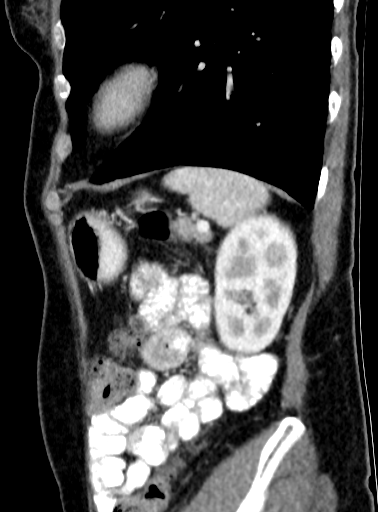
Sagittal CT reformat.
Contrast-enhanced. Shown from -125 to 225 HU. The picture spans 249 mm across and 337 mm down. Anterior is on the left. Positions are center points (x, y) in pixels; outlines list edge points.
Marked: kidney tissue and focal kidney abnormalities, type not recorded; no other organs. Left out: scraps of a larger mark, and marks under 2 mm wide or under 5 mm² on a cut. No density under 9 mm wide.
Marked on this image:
Left kidney tissue: outline (260, 214) (273, 215) (287, 225) (293, 233) (297, 245) (296, 282) (290, 306) (282, 323) (279, 334) (274, 341) (268, 347) (252, 353) (234, 352) (228, 350) (221, 342) (215, 321) (214, 296) (216, 283) (216, 259) (218, 250) (227, 234) (242, 221).
The left kidney shows no marked focal lesion here.